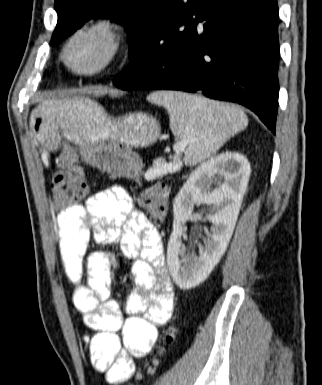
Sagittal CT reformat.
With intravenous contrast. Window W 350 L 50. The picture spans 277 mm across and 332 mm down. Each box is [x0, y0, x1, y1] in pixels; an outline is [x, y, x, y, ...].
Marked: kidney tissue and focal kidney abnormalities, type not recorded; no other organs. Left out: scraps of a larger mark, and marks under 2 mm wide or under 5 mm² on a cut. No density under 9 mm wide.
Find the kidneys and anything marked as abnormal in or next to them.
The left renal parenchyma is at [165, 150, 252, 293].